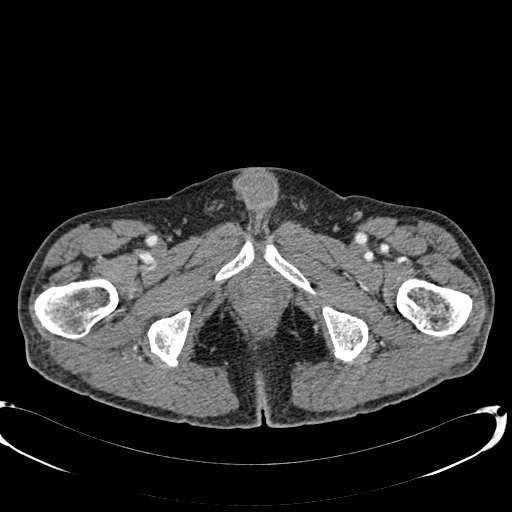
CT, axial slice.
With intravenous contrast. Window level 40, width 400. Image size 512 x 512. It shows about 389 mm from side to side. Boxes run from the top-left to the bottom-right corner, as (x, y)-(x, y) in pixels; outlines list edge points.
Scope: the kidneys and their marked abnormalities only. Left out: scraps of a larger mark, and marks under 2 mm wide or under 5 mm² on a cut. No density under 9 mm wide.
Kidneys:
No kidney is on this slice, which lies roughly 21 cm below the level of the kidney.